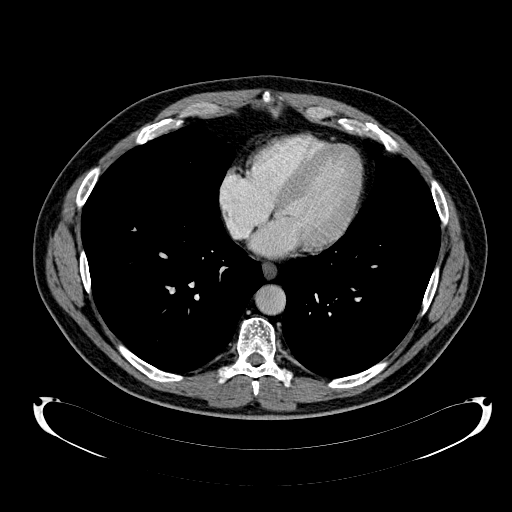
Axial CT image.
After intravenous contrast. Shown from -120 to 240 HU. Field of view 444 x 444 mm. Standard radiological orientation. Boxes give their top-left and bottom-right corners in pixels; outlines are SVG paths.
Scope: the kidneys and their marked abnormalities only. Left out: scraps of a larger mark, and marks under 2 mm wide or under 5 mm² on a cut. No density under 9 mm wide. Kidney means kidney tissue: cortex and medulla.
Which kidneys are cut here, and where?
This slice is roughly 11 cm above the level of the kidneys and shows no kidney.
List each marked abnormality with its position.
None.